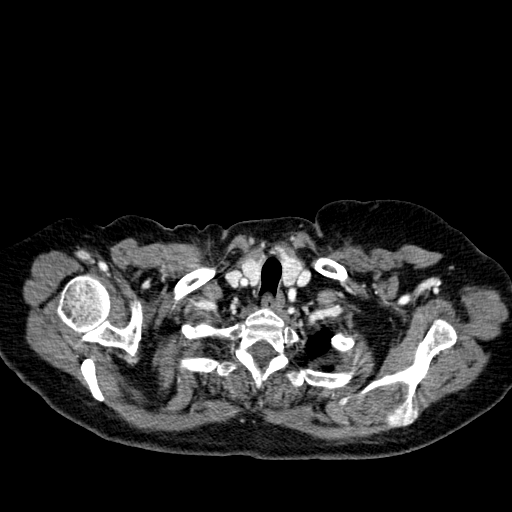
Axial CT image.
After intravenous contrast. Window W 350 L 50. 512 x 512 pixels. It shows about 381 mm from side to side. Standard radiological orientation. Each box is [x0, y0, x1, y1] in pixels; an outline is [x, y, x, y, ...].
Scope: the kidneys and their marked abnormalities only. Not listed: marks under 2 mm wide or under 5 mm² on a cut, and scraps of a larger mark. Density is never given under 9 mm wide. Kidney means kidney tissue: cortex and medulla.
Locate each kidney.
The slice lies above the level of the kidneys, by roughly 20 cm; no kidney tissue is cut.
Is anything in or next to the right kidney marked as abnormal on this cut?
No.
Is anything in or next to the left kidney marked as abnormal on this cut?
No.